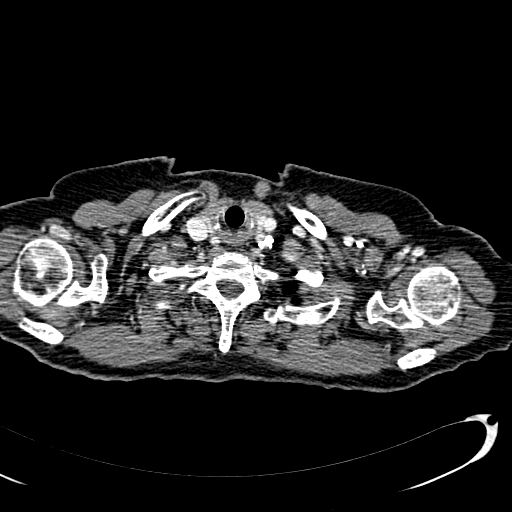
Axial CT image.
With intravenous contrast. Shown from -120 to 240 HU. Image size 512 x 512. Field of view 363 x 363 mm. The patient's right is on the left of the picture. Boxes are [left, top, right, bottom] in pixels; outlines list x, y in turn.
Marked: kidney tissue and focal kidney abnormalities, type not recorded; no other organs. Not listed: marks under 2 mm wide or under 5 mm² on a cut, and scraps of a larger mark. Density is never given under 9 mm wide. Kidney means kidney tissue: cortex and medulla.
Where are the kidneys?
The slice lies above the level of the kidneys, by about 26 cm; no kidney tissue is cut.
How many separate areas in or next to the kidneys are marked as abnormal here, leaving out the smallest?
None.